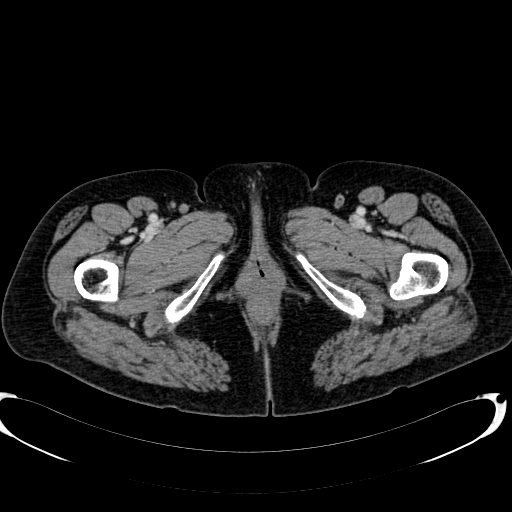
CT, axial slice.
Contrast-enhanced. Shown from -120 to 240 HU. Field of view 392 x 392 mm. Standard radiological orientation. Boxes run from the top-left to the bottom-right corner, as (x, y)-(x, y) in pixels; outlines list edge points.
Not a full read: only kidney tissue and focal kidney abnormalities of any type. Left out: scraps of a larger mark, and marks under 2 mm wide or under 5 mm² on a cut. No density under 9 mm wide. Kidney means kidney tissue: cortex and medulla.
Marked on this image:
This slice is roughly 22 cm below the level of the kidneys and shows no kidney.